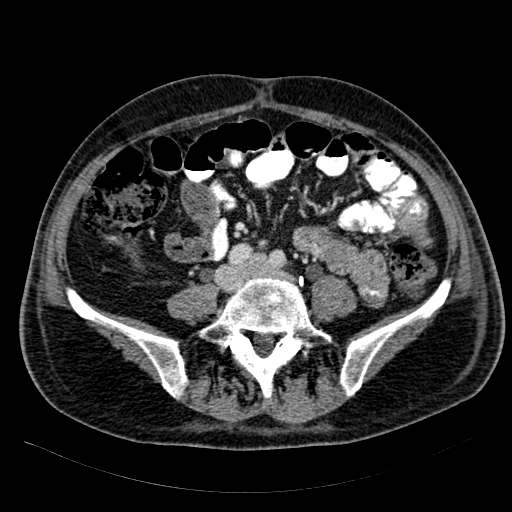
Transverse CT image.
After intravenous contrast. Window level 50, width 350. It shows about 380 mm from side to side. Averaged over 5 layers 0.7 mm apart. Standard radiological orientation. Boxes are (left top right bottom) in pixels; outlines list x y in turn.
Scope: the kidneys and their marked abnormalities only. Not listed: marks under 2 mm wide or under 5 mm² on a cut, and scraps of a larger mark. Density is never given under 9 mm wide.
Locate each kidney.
No kidney is on this slice, which lies less than 3 cm below the level of the kidneys.
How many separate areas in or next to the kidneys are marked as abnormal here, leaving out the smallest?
None.